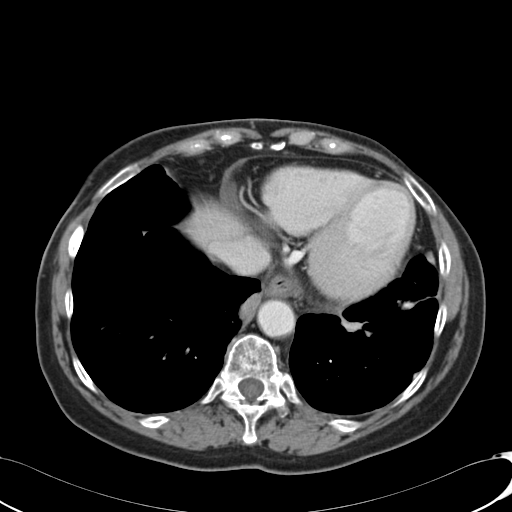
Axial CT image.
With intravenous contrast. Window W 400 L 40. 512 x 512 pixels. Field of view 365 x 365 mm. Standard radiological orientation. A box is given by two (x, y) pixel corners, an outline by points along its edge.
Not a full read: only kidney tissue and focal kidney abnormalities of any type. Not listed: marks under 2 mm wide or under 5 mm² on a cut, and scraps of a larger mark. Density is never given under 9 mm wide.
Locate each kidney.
This slice is about 3 cm above the level of the kidneys and shows no kidney.
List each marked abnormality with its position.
None.